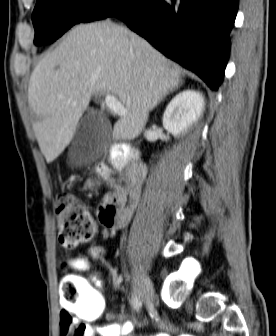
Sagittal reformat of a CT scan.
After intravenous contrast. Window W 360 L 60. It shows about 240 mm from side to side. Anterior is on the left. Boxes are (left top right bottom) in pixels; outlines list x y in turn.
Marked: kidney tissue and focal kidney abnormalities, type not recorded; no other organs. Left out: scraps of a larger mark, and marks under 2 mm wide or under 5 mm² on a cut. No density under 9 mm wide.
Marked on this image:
Right kidney tissue: (160 88 208 138).
The right kidney shows no marked focal lesion here.